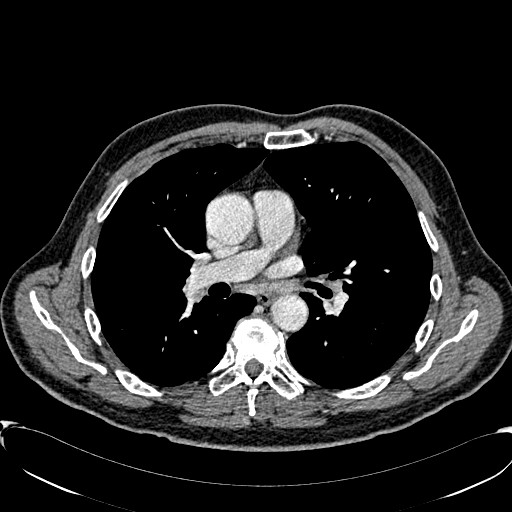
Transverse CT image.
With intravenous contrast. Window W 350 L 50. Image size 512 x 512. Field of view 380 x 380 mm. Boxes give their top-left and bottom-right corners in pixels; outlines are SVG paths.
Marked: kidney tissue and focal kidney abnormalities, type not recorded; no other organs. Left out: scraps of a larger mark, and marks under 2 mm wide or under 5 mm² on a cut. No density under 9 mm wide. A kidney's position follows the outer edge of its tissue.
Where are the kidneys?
This slice is roughly 14 cm above the level of the kidney and shows no kidney.
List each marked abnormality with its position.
None.